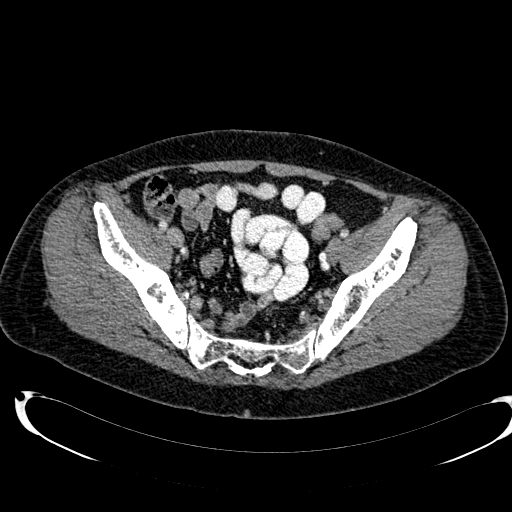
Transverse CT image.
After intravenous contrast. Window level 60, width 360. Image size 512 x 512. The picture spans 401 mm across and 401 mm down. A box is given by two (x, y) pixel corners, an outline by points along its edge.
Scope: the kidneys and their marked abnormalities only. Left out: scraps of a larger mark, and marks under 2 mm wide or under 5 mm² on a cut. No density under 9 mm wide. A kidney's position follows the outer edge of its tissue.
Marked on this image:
This slice is roughly 8 cm below the level of the kidneys and shows no kidney.